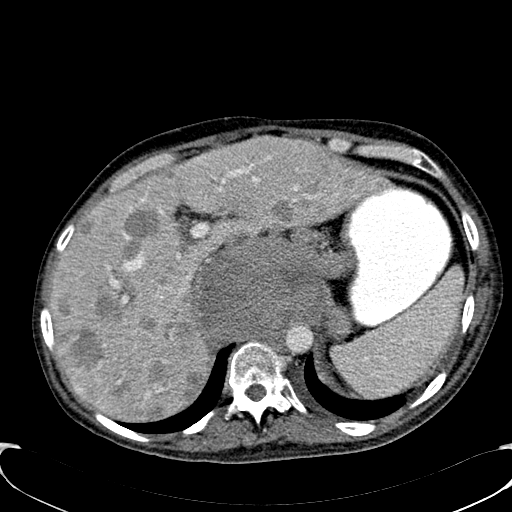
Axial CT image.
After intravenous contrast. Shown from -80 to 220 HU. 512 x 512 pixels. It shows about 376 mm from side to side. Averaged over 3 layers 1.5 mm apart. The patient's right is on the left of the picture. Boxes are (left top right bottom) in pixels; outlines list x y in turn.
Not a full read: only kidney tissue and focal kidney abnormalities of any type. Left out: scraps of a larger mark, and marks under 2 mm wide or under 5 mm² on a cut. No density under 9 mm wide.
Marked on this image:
No kidney is on this slice, which lies about 3 cm above the level of the kidneys.